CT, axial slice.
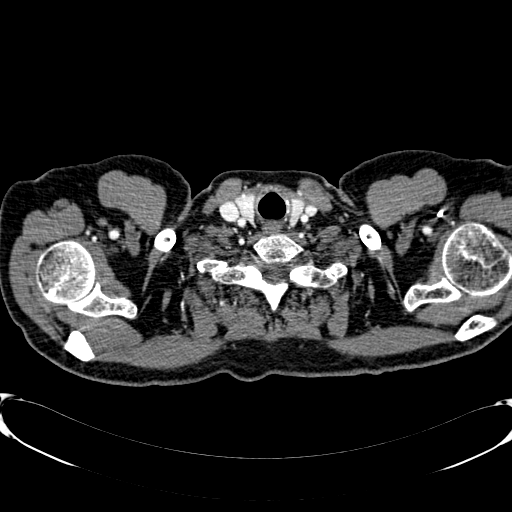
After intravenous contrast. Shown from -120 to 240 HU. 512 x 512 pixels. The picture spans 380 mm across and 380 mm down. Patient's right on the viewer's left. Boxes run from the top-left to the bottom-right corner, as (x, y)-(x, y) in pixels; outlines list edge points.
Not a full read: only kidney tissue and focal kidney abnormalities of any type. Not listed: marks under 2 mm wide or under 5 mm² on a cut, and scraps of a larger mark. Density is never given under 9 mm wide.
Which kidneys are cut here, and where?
The slice lies above the level of the kidneys, by about 31 cm; no kidney tissue is cut.
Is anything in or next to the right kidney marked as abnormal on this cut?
No.
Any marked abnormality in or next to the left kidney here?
No.